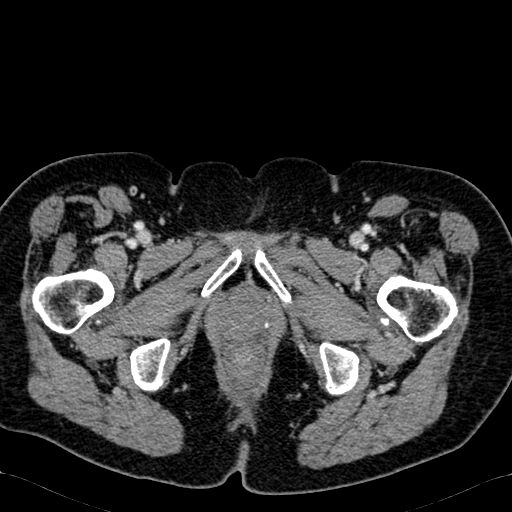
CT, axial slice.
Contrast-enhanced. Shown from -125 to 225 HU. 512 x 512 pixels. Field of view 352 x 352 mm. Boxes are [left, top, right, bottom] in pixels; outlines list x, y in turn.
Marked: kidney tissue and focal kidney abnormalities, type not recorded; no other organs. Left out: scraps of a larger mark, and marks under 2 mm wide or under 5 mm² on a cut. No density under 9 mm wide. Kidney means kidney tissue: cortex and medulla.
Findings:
No kidney is on this slice, which lies about 20 cm below the level of the kidney.